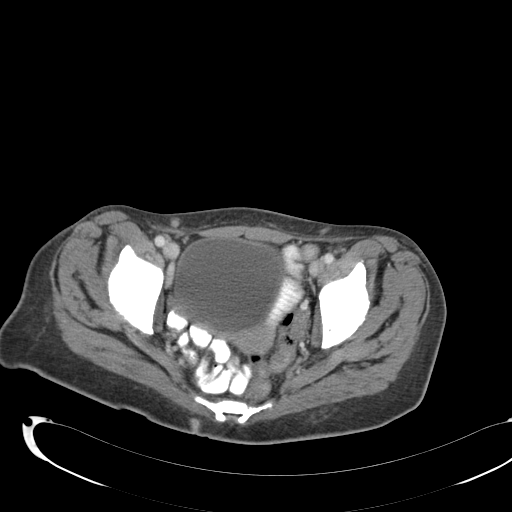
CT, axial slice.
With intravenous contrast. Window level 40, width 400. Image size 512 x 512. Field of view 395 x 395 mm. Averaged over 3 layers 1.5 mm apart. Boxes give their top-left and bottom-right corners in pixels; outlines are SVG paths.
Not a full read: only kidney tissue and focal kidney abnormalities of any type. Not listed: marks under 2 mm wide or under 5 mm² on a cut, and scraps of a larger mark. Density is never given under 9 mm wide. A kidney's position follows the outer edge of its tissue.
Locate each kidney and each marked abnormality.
The slice lies below the level of the kidneys, by roughly 11 cm; no kidney tissue is cut.